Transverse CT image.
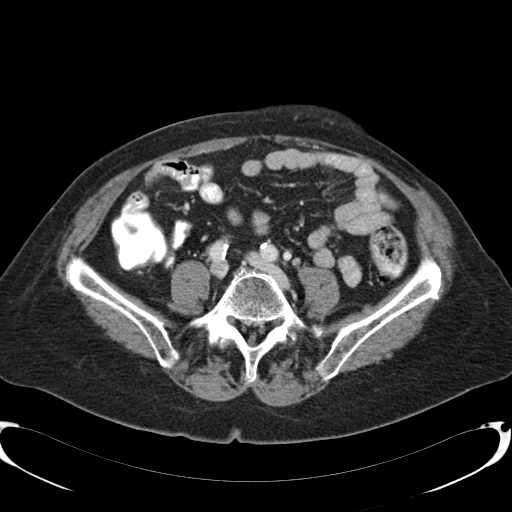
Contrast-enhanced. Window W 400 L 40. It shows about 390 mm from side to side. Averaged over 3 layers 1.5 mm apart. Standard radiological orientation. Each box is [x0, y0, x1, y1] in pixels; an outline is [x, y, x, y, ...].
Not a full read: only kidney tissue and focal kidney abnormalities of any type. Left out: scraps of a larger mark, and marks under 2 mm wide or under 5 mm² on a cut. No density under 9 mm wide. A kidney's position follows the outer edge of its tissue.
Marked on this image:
This slice is about 4 cm below the level of the kidney and shows no kidney.